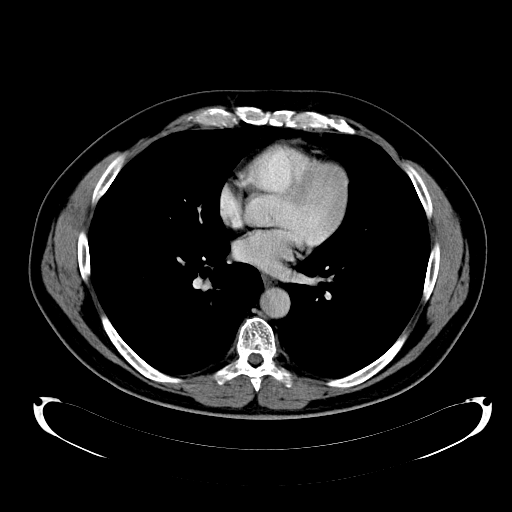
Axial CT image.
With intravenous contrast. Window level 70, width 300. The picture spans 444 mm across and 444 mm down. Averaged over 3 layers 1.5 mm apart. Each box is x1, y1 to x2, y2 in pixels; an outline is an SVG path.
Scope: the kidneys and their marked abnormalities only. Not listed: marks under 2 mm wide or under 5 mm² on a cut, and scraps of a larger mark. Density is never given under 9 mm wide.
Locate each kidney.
This slice is roughly 13 cm above the level of the kidneys and shows no kidney.
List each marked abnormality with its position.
None.